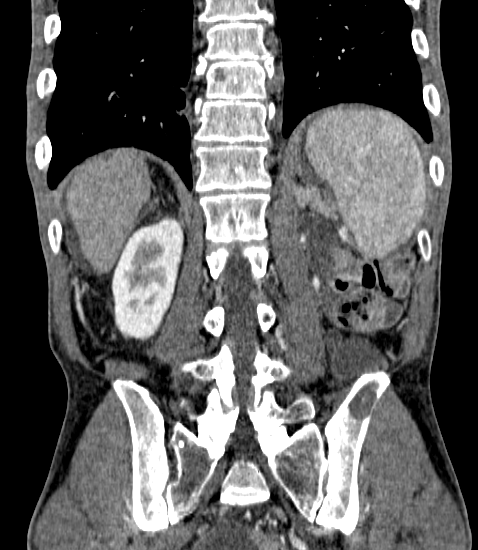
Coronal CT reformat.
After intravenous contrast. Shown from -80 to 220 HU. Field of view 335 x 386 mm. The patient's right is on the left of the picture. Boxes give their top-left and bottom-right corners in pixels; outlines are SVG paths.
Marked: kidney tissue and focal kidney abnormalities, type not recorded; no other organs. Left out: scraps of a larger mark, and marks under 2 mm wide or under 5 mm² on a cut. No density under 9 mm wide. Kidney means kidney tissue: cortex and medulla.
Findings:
Right kidney x1=110 y1=216 x2=185 y2=342. No left kidney on this image.
No focal abnormality is recorded in the right kidney on this cut.